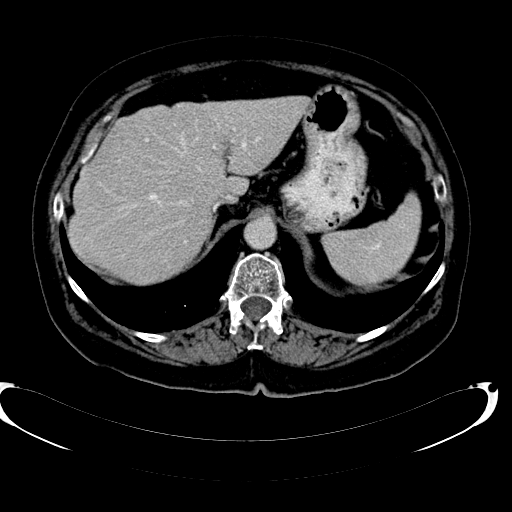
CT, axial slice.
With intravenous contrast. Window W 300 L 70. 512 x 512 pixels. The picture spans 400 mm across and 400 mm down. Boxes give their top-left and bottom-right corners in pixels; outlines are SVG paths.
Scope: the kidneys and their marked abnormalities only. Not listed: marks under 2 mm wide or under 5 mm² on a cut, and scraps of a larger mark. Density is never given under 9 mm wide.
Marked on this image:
The slice lies above the level of the kidneys, by less than 3 cm; no kidney tissue is cut.